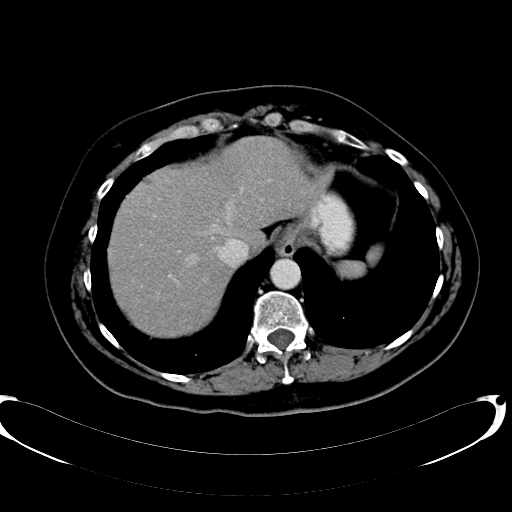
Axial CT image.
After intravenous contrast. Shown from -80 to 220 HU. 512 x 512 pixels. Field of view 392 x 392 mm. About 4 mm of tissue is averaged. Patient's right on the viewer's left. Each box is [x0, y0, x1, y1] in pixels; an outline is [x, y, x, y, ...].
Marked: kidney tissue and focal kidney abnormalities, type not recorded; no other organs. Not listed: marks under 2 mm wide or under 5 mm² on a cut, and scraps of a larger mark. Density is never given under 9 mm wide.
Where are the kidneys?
No kidney is on this slice, which lies roughly 3 cm above the level of the kidneys.
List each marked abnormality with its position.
None.